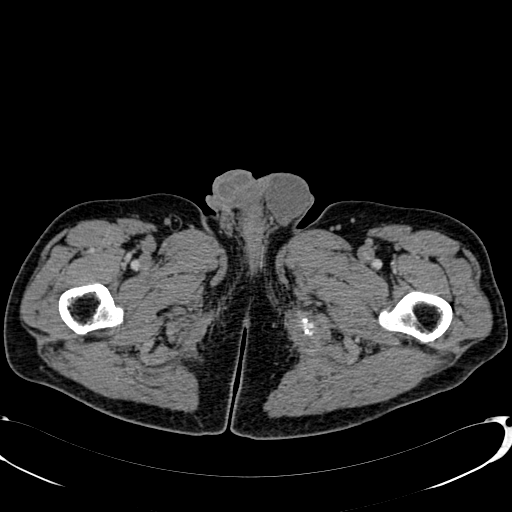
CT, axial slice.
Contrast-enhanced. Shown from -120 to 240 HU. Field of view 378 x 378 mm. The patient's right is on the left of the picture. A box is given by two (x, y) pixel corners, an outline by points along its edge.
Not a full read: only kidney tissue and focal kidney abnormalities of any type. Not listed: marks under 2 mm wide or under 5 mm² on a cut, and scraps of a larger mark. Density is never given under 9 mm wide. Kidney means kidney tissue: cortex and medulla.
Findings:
No kidney is on this slice, which lies about 22 cm below the level of the kidneys.